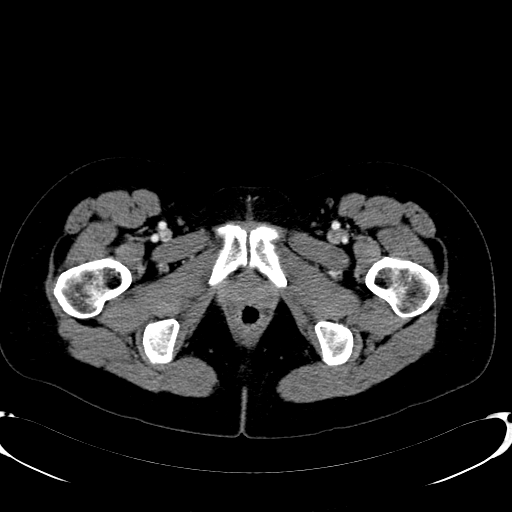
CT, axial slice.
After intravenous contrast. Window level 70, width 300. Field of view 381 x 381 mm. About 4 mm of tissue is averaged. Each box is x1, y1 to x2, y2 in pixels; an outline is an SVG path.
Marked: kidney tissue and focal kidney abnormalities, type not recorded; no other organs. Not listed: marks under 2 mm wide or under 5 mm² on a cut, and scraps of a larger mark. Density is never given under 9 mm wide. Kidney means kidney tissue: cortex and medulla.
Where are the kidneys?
This slice is roughly 22 cm below the level of the kidneys and shows no kidney.
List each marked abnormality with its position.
None.